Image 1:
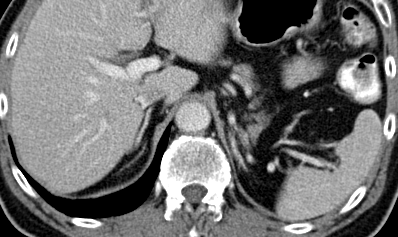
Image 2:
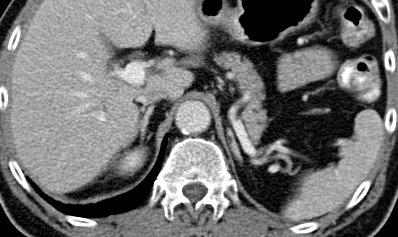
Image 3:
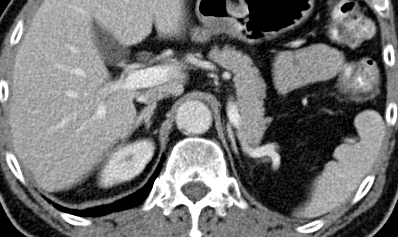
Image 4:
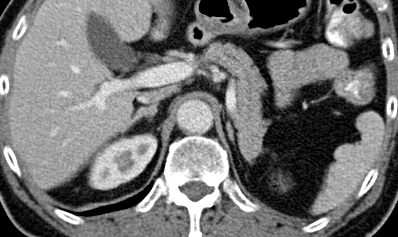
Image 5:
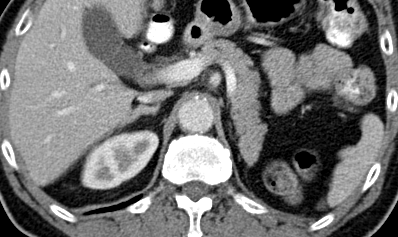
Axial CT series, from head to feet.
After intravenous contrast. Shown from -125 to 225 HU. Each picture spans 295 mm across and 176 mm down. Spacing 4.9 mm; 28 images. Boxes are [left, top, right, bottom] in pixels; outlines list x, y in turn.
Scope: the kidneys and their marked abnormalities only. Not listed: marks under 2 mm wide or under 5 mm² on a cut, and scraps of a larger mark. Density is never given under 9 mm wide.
The right kidney comes into view on image 2. On image 5, right kidney [81, 130, 161, 191]. No focal lesion is marked on images 1 to 5.
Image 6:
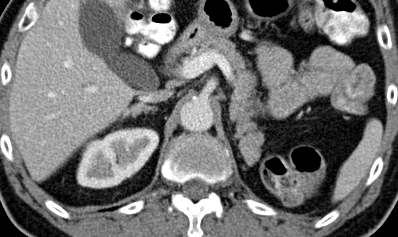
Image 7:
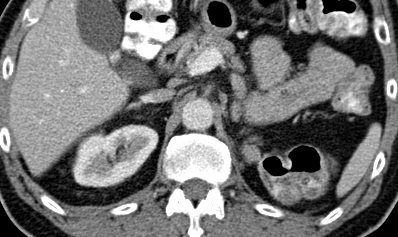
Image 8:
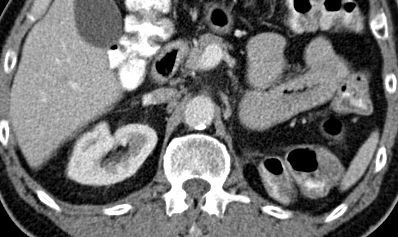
On image 6, right kidney [75, 127, 161, 189]. Images 6 to 8: no focal lesion recorded.
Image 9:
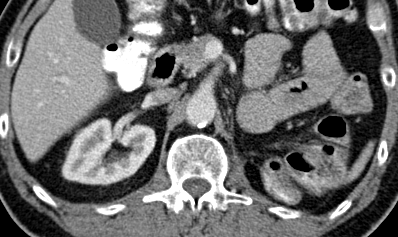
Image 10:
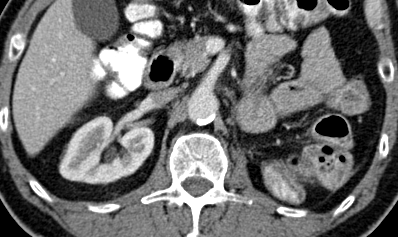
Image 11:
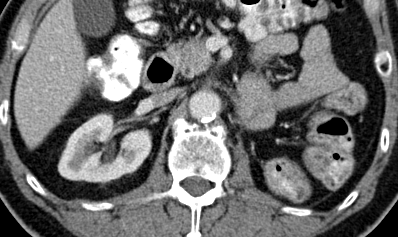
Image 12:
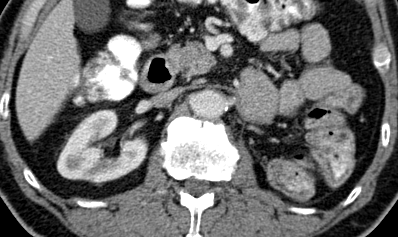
On image 9, right kidney [61, 117, 157, 186]. No focal lesion is marked on images 9 to 12.
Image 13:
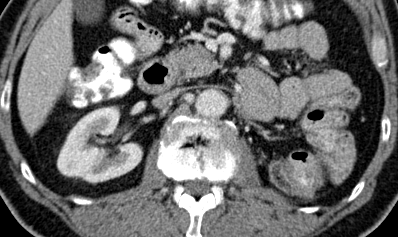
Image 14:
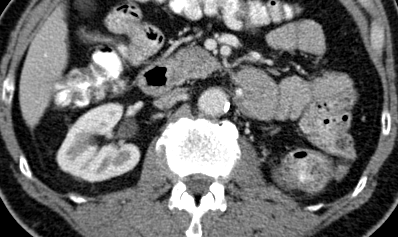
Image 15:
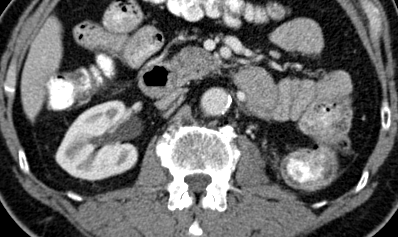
Image 15: right kidney [54, 99, 139, 181]. Images 13 to 15: no focal lesion recorded.
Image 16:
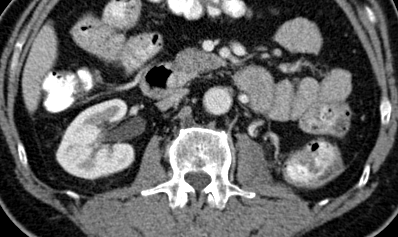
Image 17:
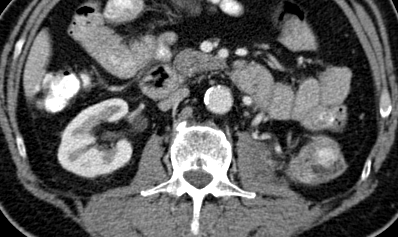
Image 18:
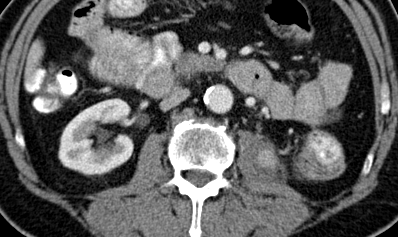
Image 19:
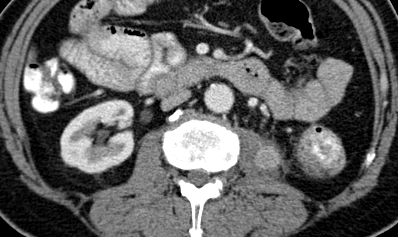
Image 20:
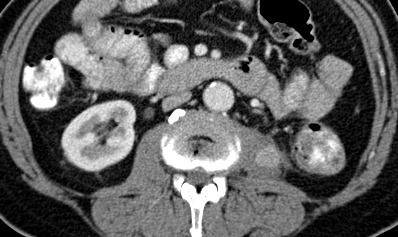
Image 19: right kidney [59, 98, 136, 174]. Images 16 to 20: no focal lesion recorded.
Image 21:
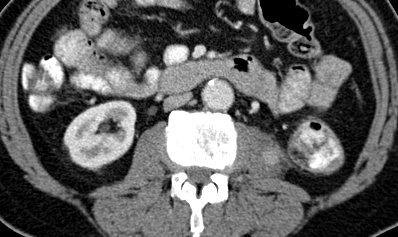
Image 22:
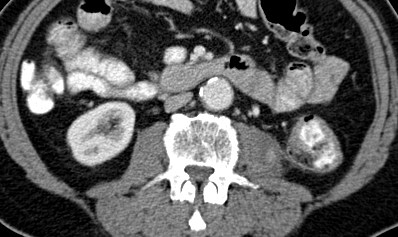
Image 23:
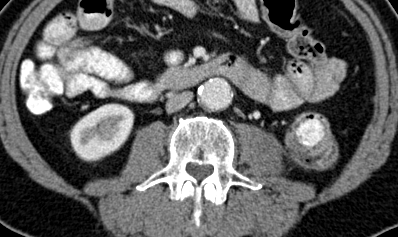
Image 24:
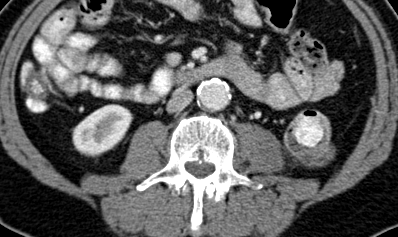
On image 24, right kidney [71, 103, 132, 156]. Images 21 to 24: no focal lesion recorded.
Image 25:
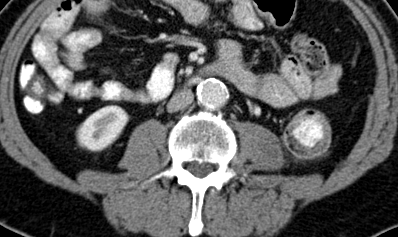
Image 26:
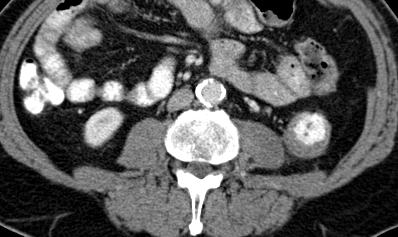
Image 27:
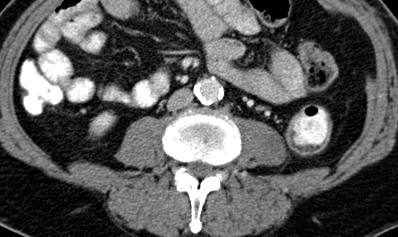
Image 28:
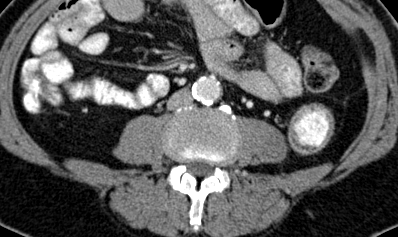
Image 26: right kidney [84, 106, 124, 147]. No focal lesion is marked on images 25 to 28. Right kidney: last seen on image 27.
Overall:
Right kidney: about 13.5 cm long, about 190 mL of kidney tissue, no marked focal lesions.
The left kidney is absent.